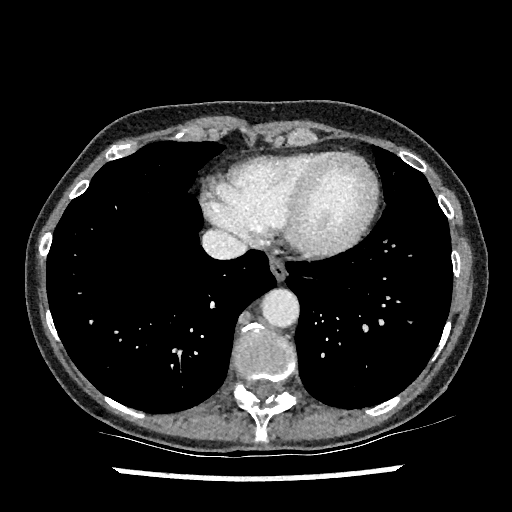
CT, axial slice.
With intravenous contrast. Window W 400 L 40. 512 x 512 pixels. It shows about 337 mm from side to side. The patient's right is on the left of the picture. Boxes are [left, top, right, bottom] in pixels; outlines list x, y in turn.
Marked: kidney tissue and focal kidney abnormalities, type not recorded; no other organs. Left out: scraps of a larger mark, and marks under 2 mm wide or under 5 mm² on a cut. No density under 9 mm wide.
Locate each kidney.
No kidney is on this slice, which lies about 5 cm above the level of the kidneys.
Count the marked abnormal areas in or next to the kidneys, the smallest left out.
None.